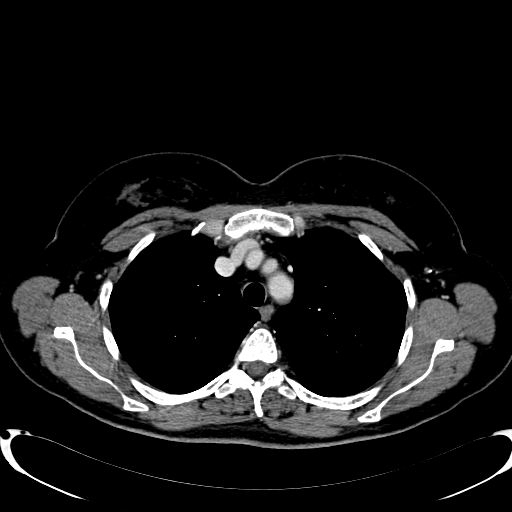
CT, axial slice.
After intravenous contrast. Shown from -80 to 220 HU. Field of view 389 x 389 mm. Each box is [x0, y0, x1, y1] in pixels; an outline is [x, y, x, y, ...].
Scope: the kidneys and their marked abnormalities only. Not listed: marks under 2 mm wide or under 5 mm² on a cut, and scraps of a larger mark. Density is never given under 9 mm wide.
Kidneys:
No kidney is on this slice, which lies about 19 cm above the level of the kidneys.